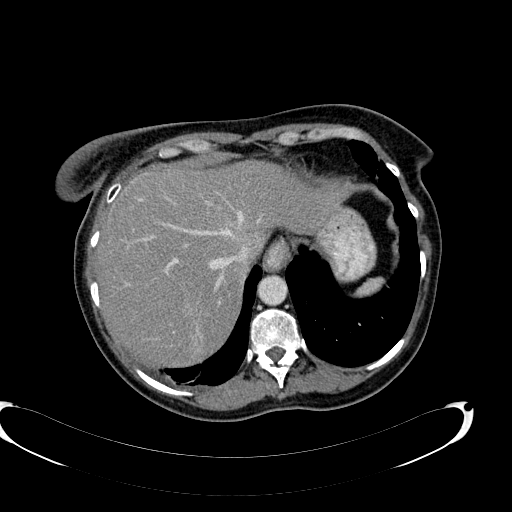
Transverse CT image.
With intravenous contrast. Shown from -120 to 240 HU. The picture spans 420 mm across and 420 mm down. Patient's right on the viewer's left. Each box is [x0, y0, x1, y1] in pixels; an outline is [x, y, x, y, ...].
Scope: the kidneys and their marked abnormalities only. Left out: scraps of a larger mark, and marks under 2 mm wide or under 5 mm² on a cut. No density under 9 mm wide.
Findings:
This slice is roughly 3 cm above the level of the kidneys and shows no kidney.